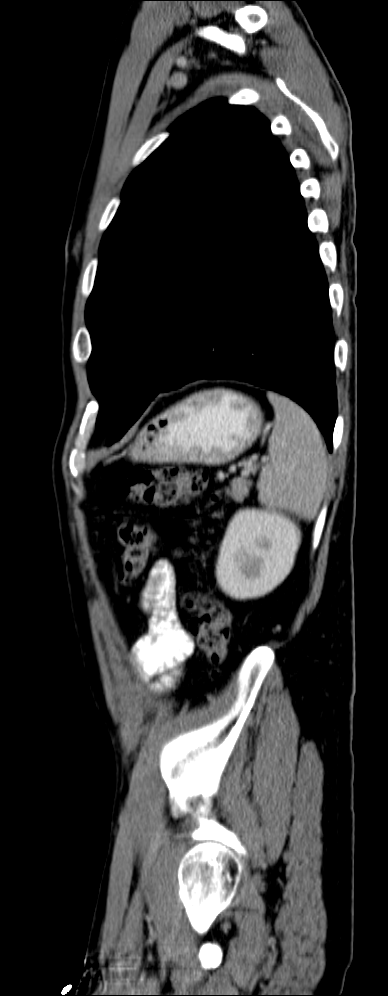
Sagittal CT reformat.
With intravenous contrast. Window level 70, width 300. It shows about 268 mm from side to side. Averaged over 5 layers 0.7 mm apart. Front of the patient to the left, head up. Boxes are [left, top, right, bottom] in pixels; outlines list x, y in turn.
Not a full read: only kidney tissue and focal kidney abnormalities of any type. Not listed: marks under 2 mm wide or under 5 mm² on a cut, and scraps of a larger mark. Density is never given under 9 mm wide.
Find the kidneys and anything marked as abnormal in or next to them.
Left kidney tissue: [214, 506, 302, 600].
No focal abnormality is marked in the left kidney on this image.